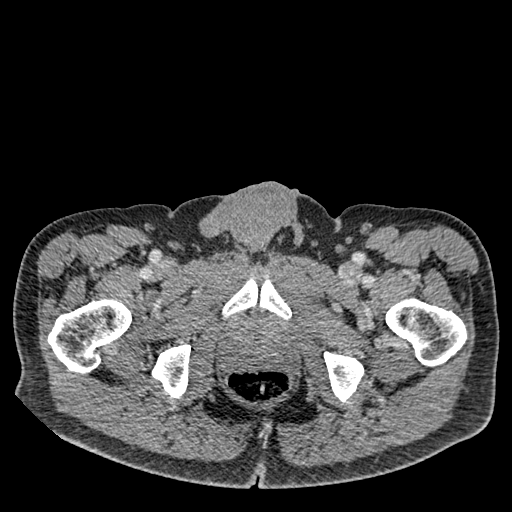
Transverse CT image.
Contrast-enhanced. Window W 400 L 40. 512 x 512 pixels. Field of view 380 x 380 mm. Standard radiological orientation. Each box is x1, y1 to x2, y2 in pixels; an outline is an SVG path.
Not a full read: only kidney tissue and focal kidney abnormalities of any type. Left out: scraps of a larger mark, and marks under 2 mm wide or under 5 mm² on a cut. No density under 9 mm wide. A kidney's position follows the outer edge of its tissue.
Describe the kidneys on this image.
This slice is roughly 19 cm below the level of the kidney and shows no kidney.